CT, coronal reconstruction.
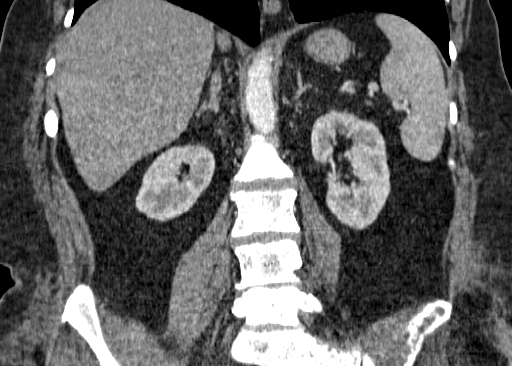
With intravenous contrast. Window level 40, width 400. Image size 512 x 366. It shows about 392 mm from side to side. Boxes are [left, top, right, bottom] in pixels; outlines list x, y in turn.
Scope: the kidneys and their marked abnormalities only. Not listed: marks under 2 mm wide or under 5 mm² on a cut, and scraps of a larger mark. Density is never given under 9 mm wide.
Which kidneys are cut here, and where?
The right renal parenchyma is at [134, 143, 217, 221]. Left kidney [309, 110, 393, 231].
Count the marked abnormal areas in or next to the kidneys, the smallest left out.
None.
No focal abnormality is marked in either kidney on this image.